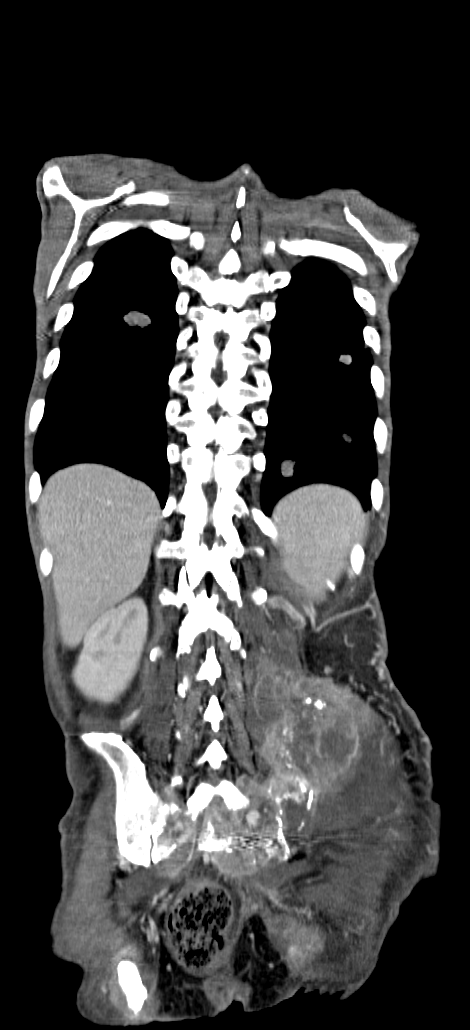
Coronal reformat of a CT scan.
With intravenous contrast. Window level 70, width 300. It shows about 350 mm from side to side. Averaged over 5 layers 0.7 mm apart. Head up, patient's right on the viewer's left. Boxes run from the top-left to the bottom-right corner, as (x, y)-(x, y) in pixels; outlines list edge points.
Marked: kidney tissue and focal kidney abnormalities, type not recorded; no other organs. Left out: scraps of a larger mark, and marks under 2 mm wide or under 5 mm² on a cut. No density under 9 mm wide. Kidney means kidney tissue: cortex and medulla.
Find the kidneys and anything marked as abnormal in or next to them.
Right kidney (72, 597)-(149, 704). The left kidney is not seen on this cut.
No abnormality is recorded in the right kidney on this cut.